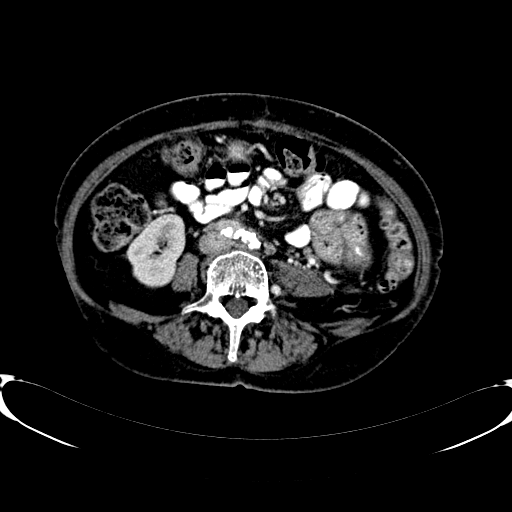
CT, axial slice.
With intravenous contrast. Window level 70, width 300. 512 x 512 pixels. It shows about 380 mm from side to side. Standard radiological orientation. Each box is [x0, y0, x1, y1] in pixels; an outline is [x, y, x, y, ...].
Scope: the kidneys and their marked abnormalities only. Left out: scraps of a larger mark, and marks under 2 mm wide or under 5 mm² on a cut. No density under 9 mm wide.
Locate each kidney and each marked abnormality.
Right kidney [125, 212, 188, 289], cut through its lower pole. The left kidney is absent.